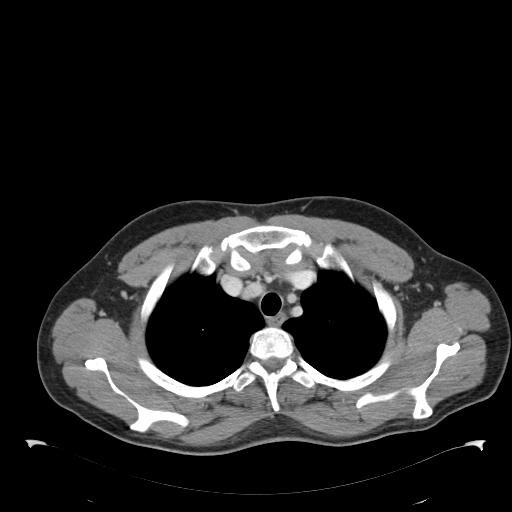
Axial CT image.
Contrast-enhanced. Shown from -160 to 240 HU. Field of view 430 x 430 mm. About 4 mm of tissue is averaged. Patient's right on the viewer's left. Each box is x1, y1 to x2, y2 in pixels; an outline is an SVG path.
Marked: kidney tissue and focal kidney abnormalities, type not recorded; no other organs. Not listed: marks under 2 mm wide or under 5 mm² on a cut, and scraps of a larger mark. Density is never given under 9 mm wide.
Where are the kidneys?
The slice lies above the level of the kidneys, by roughly 23 cm; no kidney tissue is cut.
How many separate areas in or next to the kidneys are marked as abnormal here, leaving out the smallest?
None.